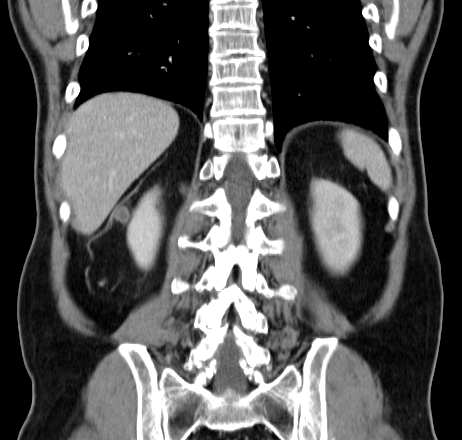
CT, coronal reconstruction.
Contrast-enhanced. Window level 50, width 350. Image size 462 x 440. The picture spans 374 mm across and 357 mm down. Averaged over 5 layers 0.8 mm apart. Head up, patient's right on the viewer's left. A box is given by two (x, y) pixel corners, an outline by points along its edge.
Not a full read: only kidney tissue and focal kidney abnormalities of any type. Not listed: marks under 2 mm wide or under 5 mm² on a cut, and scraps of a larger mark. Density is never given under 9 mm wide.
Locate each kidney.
Right kidney tissue: outline (157, 190) (159, 191) (160, 198) (155, 207) (159, 214) (161, 231) (158, 244) (156, 247) (156, 255) (154, 260) (147, 268) (143, 268) (136, 260) (134, 251) (129, 242) (130, 226) (141, 200) (147, 194). Left kidney tissue: outline (319, 179) (331, 181) (341, 186) (349, 192) (358, 203) (361, 219) (361, 244) (355, 260) (344, 271) (336, 271) (331, 269) (326, 264) (318, 248) (315, 233) (313, 230) (312, 211) (314, 208) (314, 199) (312, 196) (312, 184) (314, 181).
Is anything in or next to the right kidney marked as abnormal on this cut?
None to list on this cut.
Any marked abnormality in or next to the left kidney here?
No. No focal lesion is recorded in the left kidney on this cut.